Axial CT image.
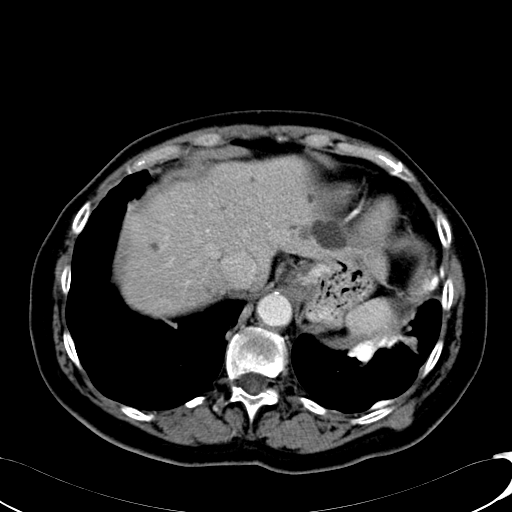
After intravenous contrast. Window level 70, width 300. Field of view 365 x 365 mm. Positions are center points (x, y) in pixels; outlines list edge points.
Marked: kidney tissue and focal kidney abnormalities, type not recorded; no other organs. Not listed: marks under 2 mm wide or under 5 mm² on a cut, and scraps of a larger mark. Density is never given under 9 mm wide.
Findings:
No kidney is on this slice, which lies less than 3 cm above the level of the kidneys.